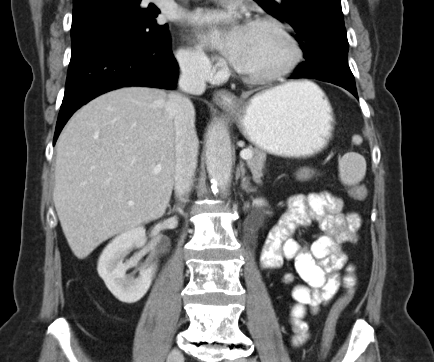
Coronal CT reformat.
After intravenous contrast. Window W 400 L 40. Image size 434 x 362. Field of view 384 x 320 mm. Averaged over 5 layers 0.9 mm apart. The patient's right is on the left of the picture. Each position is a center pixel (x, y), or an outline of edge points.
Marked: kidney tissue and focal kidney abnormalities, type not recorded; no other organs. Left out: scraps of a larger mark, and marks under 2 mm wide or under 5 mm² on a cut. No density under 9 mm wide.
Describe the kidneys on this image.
Right kidney tissue: outline (138, 226) (143, 226) (145, 228) (146, 241) (144, 246) (137, 249) (133, 249) (125, 257) (124, 261) (129, 264) (129, 268) (126, 272) (129, 276) (136, 277) (144, 268) (152, 262) (156, 263) (156, 271) (145, 295) (137, 302) (125, 303) (122, 302) (111, 292) (99, 275) (98, 260) (107, 244) (116, 235) (126, 229). The left kidney is barely touched by this cut.
The right kidney shows no marked abnormality here.